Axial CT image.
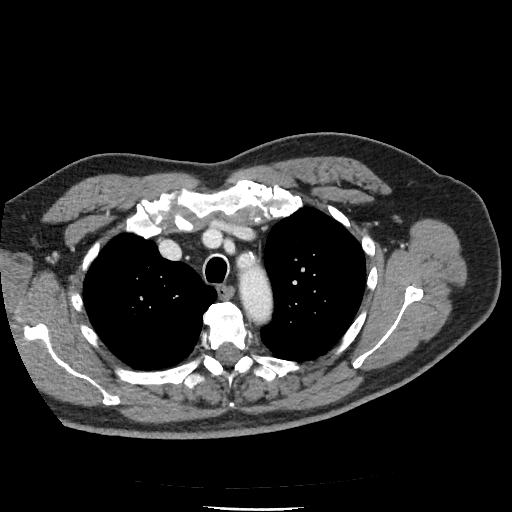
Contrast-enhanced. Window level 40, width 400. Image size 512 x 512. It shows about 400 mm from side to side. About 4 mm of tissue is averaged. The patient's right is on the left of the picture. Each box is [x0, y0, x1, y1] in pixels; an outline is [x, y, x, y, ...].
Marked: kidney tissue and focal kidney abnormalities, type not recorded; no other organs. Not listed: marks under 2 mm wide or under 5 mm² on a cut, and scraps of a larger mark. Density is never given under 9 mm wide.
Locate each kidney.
The slice lies above the level of the kidney, by about 19 cm; no kidney tissue is cut.
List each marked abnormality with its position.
None.